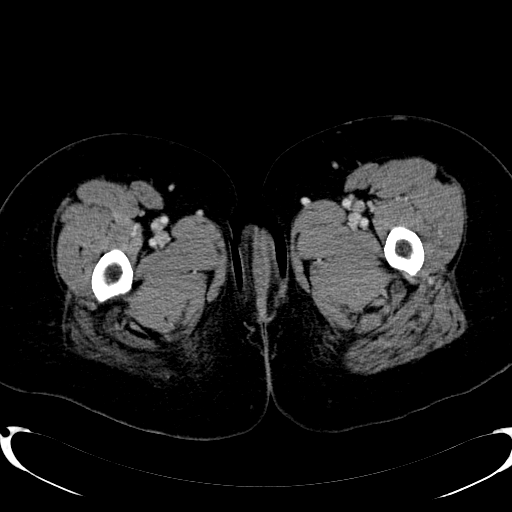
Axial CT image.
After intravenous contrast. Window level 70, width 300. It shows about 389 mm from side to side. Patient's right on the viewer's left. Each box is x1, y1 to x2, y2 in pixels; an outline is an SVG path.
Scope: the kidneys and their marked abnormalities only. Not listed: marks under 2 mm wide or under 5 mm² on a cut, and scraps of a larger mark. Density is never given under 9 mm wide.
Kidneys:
No kidney is on this slice, which lies roughly 26 cm below the level of the kidneys.